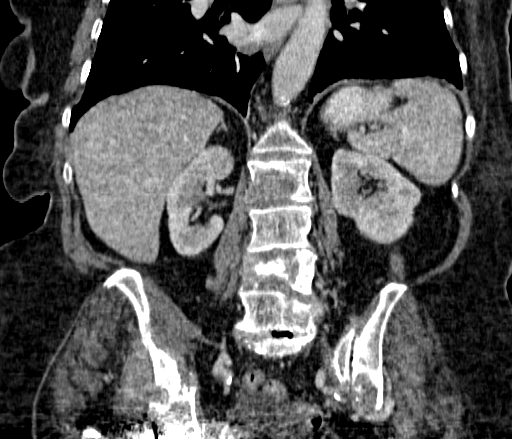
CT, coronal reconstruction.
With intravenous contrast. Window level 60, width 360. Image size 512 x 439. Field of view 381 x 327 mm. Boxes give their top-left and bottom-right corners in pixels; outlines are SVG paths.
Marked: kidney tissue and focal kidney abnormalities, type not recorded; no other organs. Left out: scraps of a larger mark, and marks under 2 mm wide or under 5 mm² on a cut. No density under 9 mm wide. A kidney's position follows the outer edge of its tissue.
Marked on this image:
The right renal parenchyma is at x1=165 y1=145 x2=236 y2=258. Left kidney tissue: x1=329 y1=147 x2=423 y2=246.
No focal lesion is recorded in either kidney on this cut.